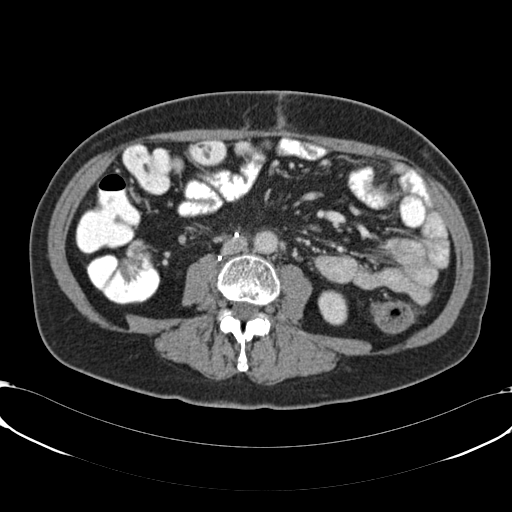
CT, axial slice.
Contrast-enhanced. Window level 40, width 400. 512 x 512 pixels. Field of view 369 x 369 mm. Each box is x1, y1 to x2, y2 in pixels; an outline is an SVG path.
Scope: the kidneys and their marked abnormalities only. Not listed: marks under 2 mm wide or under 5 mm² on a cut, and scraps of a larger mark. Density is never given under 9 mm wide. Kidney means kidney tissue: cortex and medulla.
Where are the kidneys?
This cut lies at the very end of the right kidney. Left kidney x1=316 y1=289 x2=349 y2=327, at the level of its lower pole.
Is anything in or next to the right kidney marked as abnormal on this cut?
No.
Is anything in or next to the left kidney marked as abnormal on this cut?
No. No lesion is recorded in the left kidney on this cut.